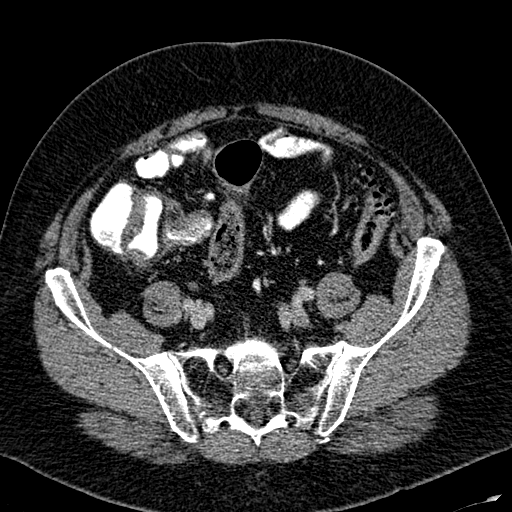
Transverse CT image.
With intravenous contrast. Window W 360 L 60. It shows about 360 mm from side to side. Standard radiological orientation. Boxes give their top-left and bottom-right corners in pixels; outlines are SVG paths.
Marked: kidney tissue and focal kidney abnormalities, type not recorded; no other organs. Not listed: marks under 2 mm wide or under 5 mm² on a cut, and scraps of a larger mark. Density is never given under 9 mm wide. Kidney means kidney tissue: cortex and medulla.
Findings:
This slice is roughly 9 cm below the level of the kidneys and shows no kidney.